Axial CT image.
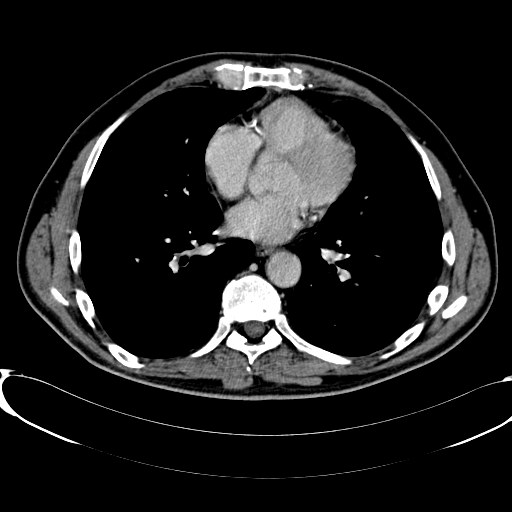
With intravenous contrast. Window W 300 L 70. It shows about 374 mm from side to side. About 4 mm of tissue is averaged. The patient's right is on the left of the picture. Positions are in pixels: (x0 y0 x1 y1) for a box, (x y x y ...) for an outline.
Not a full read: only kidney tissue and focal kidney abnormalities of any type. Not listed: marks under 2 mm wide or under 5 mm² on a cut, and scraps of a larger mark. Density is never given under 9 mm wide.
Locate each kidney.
The slice lies above the level of the kidneys, by roughly 10 cm; no kidney tissue is cut.
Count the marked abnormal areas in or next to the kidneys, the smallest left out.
None.